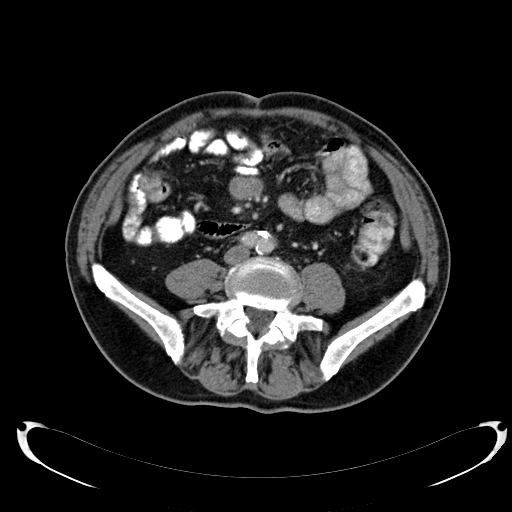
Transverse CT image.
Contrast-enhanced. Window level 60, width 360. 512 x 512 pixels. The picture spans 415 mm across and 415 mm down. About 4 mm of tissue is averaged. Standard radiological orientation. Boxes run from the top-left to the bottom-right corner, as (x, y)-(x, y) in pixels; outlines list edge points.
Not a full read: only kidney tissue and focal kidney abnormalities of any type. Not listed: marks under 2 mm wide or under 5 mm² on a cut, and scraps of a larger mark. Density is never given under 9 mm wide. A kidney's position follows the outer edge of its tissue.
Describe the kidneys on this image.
The slice lies below the level of the kidneys, by less than 3 cm; no kidney tissue is cut.